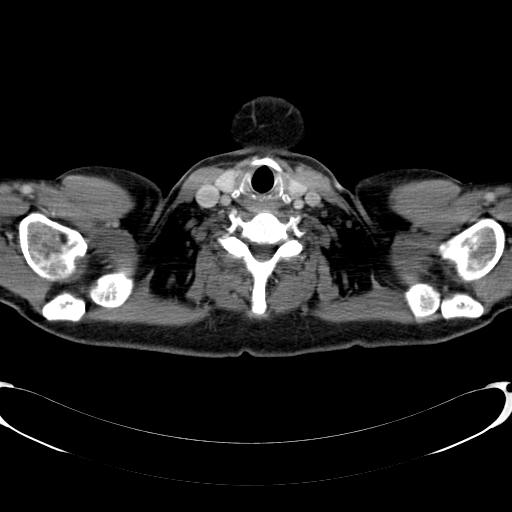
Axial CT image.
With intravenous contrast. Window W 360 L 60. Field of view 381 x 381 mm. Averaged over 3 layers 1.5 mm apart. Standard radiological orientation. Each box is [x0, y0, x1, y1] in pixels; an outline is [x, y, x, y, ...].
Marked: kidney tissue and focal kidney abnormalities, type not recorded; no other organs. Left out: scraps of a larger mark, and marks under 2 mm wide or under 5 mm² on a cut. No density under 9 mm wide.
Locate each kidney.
No kidney is on this slice, which lies roughly 27 cm above the level of the kidneys.
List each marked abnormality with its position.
None.